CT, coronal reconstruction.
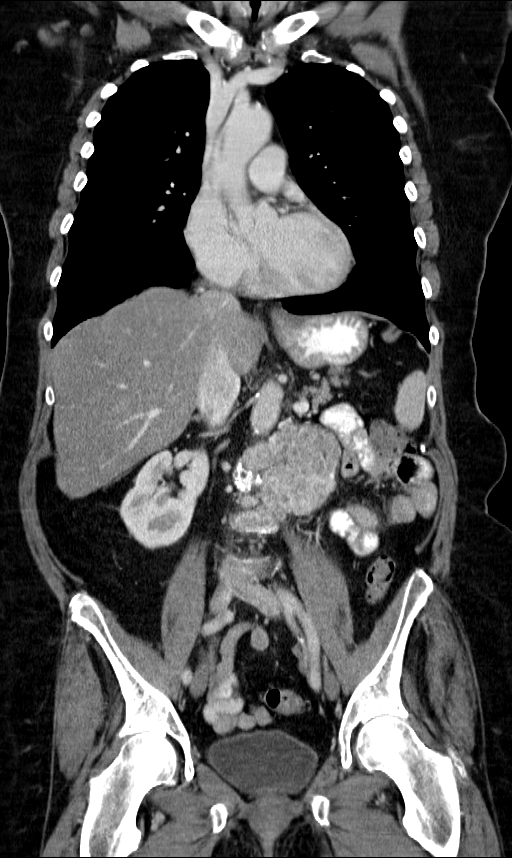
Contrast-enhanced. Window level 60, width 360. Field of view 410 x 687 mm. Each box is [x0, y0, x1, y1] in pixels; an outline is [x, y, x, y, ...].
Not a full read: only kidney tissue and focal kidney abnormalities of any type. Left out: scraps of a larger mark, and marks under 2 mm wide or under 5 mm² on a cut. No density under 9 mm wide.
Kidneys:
Right kidney [120, 449, 209, 549]. The left renal fossa holds no kidney.
The right kidney shows no marked focal abnormality here.